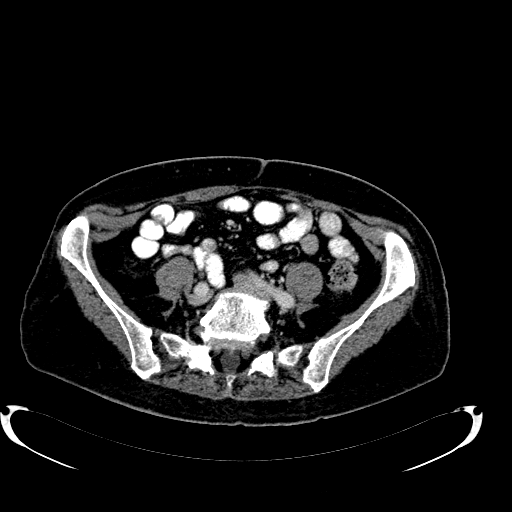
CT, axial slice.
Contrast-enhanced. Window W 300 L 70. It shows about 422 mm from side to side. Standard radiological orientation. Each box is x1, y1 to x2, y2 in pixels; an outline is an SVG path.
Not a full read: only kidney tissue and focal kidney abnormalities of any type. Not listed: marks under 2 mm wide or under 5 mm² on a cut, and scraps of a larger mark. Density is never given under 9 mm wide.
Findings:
The slice lies below the level of the kidneys, by roughly 6 cm; no kidney tissue is cut.